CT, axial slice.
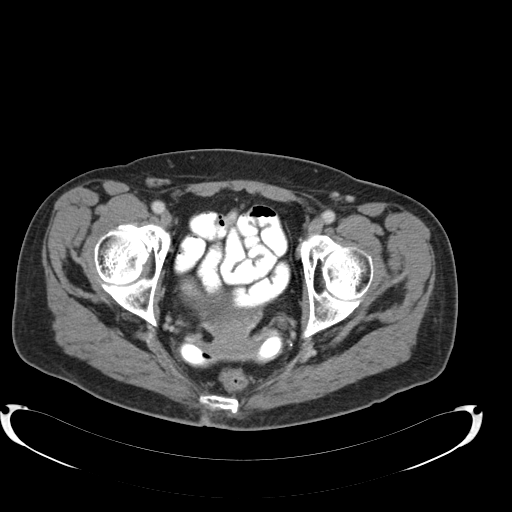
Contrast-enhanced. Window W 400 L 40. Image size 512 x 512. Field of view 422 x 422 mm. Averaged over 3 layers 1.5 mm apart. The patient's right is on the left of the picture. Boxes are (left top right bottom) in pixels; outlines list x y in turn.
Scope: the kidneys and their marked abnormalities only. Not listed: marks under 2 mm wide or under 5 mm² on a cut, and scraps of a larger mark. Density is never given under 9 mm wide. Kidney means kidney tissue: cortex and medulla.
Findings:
The slice lies below the level of the kidneys, by roughly 17 cm; no kidney tissue is cut.